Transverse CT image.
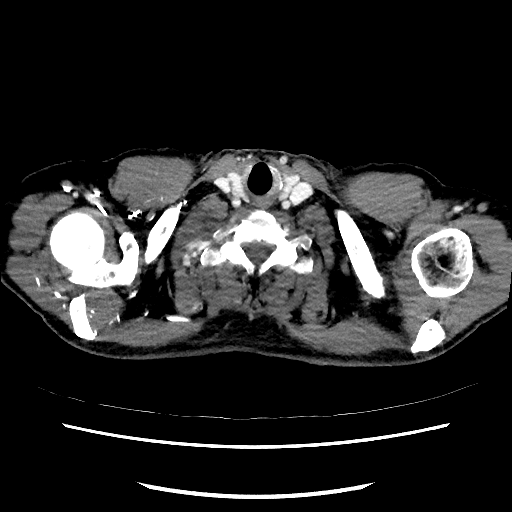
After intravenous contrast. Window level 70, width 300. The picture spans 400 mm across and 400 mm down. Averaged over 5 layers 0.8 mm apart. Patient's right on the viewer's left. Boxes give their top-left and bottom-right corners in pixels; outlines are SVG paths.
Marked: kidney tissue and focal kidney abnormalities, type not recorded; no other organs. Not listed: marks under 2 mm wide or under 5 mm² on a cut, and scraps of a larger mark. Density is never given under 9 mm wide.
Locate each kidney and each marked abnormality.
This slice is about 26 cm above the level of the kidneys and shows no kidney.